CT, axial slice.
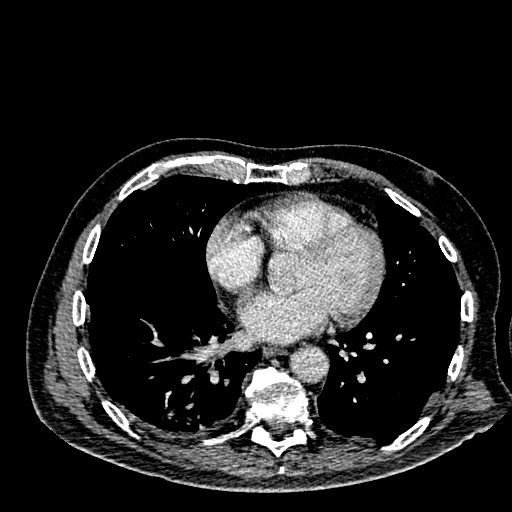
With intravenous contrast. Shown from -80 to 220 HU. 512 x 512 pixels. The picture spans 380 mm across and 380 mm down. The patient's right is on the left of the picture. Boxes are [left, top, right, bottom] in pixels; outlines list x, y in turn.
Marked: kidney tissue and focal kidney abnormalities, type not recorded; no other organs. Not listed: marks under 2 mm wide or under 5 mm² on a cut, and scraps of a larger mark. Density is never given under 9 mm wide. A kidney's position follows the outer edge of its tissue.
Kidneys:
The slice lies above the level of the kidney, by about 11 cm; no kidney tissue is cut.